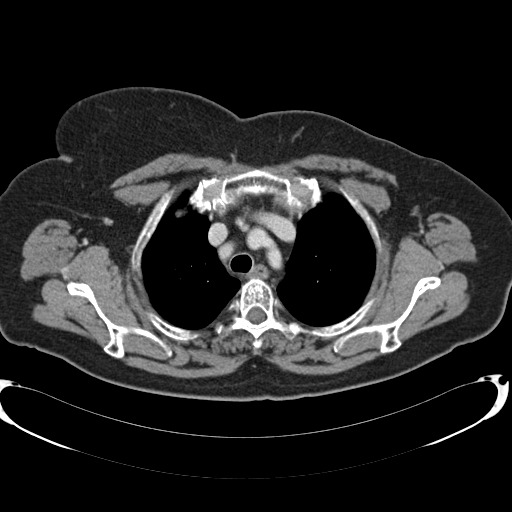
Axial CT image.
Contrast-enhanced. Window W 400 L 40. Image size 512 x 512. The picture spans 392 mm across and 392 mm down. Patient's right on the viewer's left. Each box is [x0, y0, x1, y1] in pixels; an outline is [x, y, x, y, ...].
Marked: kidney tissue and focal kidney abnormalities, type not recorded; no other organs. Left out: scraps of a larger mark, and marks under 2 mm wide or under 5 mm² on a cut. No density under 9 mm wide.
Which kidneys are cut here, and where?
No kidney is on this slice, which lies about 19 cm above the level of the kidneys.
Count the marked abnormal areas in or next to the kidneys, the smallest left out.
None.